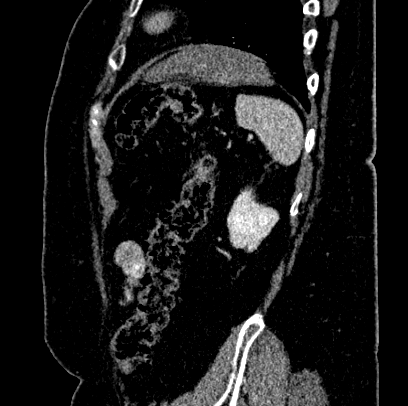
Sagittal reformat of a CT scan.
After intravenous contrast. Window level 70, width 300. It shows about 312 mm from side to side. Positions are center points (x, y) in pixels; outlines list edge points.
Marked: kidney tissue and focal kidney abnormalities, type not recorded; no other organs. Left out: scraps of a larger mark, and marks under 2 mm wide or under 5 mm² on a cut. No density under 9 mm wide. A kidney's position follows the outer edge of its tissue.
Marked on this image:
Left kidney tissue: outline (247, 191) (250, 192) (260, 203) (271, 207) (276, 212) (278, 221) (275, 223) (257, 248) (244, 252) (231, 245) (229, 231) (229, 211) (238, 197) (243, 192).
No focal lesion is recorded in the left kidney on this cut.